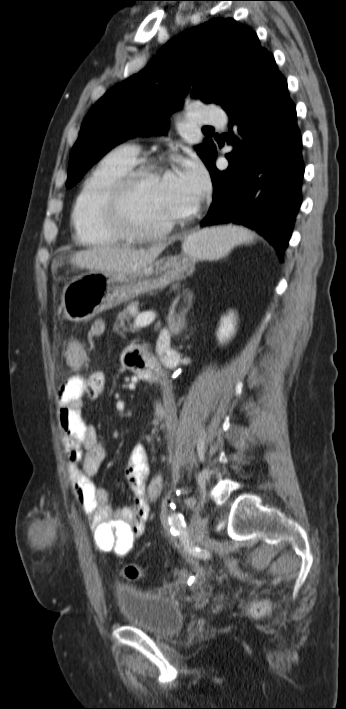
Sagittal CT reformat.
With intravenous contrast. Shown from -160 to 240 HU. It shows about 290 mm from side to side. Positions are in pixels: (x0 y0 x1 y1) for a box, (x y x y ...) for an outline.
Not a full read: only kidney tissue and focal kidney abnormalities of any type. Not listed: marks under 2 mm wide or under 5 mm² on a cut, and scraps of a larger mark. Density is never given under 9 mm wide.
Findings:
The left renal parenchyma is at (215 311 237 344).
No focal lesion is recorded in the left kidney on this cut.